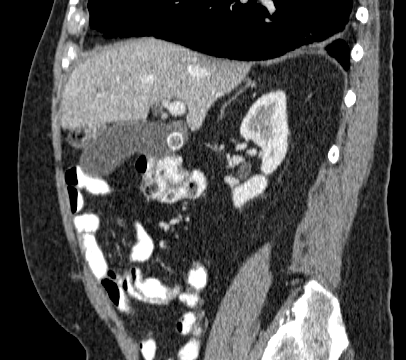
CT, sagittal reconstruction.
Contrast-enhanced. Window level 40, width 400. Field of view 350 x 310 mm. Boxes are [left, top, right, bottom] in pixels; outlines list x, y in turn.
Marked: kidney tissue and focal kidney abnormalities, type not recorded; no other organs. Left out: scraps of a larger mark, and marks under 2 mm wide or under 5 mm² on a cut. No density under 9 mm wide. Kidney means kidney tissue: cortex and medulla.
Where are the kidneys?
Right kidney tissue: in two parts, outline [254, 176, 264, 176, 266, 179, 266, 186, 264, 191, 260, 195, 250, 199, 247, 202, 245, 202, 243, 205, 236, 205, 235, 200, 233, 198, 233, 189, 237, 185, 242, 185] and outline [274, 89, 282, 91, 286, 98, 286, 114, 288, 127, 287, 150, 279, 167, 272, 172, 266, 172, 262, 168, 264, 162, 262, 160, 261, 149, 256, 143, 249, 139, 244, 139, 240, 132, 240, 128, 242, 126, 242, 122, 245, 115, 250, 110, 255, 101, 257, 101, 264, 94, 267, 94].
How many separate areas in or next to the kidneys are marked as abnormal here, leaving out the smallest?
None.
No focal abnormality is marked in the right kidney on this image.